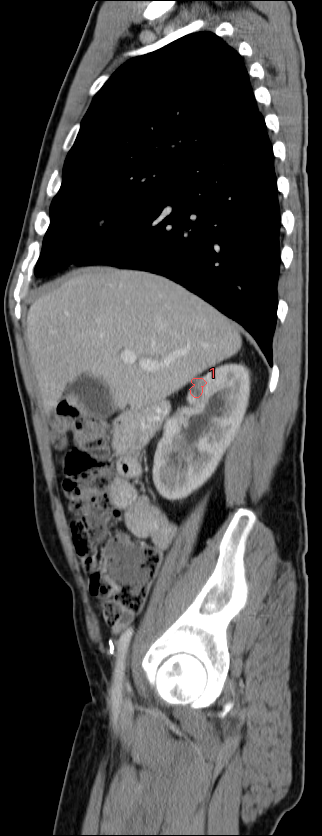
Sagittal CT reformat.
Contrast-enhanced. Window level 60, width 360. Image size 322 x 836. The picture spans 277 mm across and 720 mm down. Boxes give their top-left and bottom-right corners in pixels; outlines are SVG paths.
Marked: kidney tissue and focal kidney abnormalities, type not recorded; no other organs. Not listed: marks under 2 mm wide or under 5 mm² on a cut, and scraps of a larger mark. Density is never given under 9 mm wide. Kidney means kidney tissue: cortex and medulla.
Right kidney tissue: outline M226 363L241 364L246 368L249 374L248 401L246 412L240 427L211 477L188 497L176 501L166 500L157 491L153 480V465L157 444L163 435L166 422L169 417L175 416L179 420L182 426V432L188 442L190 444L197 442L201 434L205 430L210 429L209 425L211 421L220 413L222 403L216 398L214 402L204 410L192 409L188 402L189 392H192L196 396H198L201 392V389L199 385L204 384L202 378L208 372Z.
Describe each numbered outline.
1. 15 x 11 mm abnormality of the right kidney, anterior part, attenuation near 50 HU, darker than the nearby kidney tissue (about 110 HU).
Marked but not outlined on the picture:
Abnormality of the right kidney, at x1=170 y1=440 x2=184 y2=447; seen only at its margin on this cut.